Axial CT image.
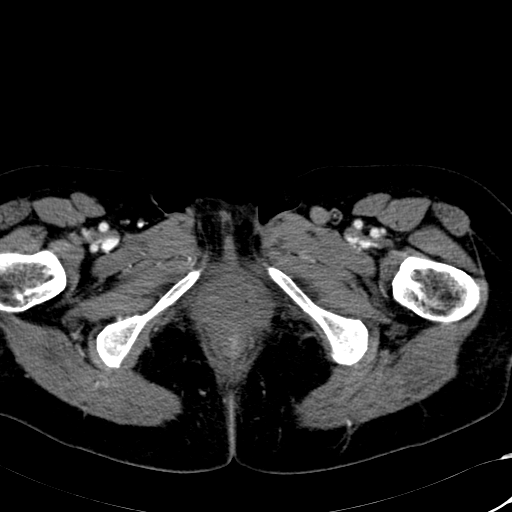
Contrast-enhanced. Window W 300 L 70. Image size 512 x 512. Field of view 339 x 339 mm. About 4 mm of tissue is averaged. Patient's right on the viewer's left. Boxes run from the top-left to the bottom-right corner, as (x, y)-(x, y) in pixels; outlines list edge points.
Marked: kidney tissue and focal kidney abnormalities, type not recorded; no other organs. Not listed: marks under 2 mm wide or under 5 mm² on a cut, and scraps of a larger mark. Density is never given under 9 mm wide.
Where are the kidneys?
This slice is roughly 21 cm below the level of the kidney and shows no kidney.
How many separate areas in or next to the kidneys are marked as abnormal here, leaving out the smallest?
None.